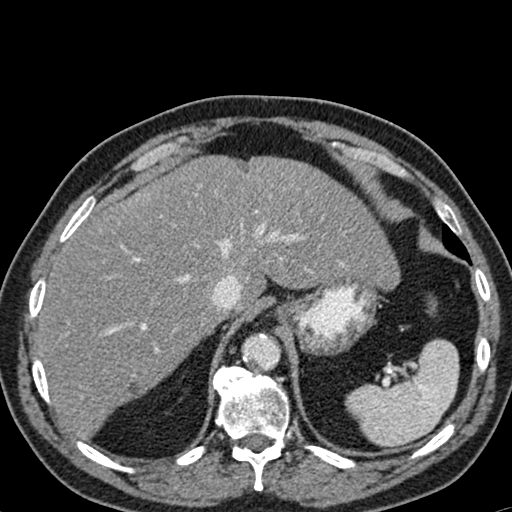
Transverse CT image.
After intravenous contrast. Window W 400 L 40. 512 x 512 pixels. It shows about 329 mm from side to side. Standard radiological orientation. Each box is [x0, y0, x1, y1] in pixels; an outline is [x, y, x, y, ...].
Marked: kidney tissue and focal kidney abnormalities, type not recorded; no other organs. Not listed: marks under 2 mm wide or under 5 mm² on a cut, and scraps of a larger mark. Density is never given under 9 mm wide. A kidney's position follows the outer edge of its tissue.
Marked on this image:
No kidney is on this slice, which lies less than 3 cm above the level of the kidneys.